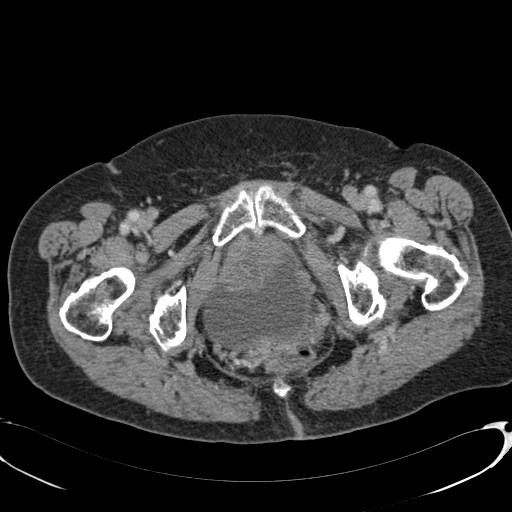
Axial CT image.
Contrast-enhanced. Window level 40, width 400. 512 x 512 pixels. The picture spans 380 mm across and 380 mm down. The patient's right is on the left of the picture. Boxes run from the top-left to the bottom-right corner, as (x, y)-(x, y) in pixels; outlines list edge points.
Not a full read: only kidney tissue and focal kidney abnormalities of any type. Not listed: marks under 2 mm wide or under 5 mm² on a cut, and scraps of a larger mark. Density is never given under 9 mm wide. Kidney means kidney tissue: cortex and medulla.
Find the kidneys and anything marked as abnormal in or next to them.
The slice lies below the level of the kidneys, by roughly 15 cm; no kidney tissue is cut.